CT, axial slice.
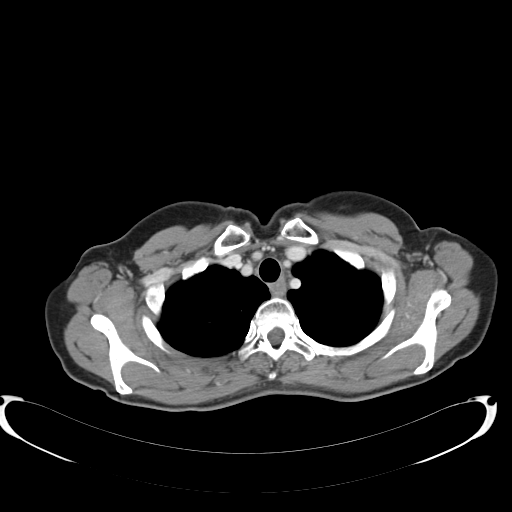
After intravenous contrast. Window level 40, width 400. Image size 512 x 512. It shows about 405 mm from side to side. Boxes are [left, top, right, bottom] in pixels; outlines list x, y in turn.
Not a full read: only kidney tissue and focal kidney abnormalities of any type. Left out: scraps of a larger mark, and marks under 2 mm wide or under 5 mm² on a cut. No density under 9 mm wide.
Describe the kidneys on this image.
No kidney is on this slice, which lies roughly 24 cm above the level of the kidney.